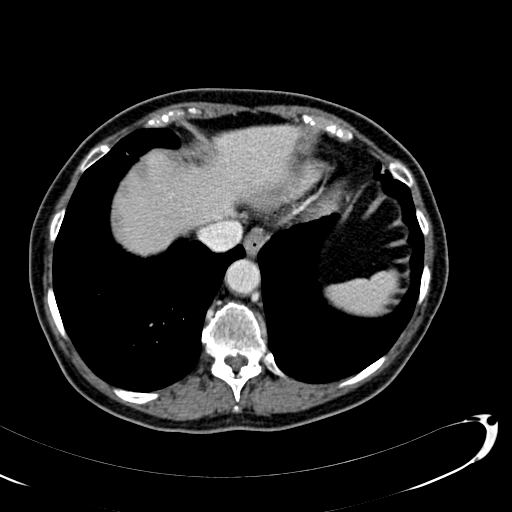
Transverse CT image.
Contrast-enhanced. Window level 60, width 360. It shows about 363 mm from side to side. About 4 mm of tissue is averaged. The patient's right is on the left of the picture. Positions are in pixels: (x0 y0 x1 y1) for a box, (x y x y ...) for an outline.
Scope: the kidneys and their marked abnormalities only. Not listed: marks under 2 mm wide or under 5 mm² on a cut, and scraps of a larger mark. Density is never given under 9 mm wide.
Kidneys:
No kidney is on this slice, which lies roughly 4 cm above the level of the kidneys.